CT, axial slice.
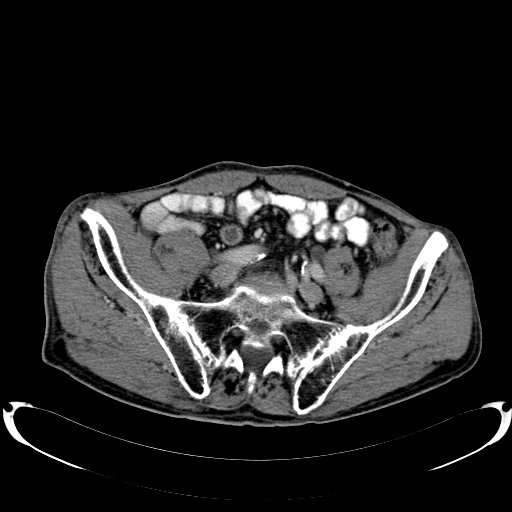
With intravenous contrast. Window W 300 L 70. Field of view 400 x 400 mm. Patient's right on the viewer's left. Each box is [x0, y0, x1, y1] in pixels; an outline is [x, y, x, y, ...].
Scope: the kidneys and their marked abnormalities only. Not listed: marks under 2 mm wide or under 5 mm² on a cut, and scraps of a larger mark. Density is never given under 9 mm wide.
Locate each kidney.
No kidney is on this slice, which lies roughly 6 cm below the level of the kidneys.
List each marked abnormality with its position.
None.